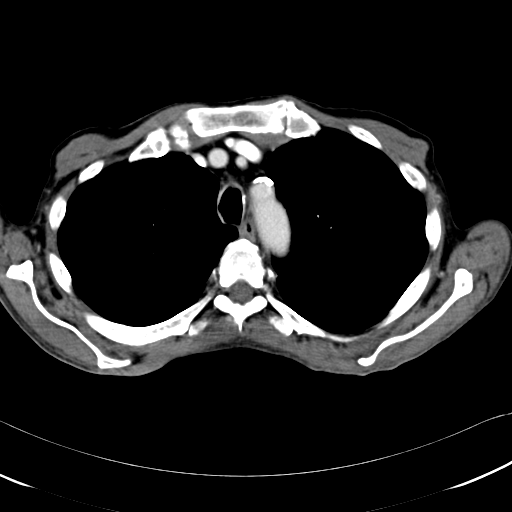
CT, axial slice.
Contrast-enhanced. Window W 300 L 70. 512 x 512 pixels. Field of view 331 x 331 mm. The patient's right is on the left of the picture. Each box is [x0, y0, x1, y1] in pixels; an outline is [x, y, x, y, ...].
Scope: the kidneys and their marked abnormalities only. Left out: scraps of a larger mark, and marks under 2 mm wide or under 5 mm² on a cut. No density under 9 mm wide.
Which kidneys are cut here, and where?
The slice lies above the level of the kidneys, by roughly 18 cm; no kidney tissue is cut.
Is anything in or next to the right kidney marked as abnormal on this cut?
No.
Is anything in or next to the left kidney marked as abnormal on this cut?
No.